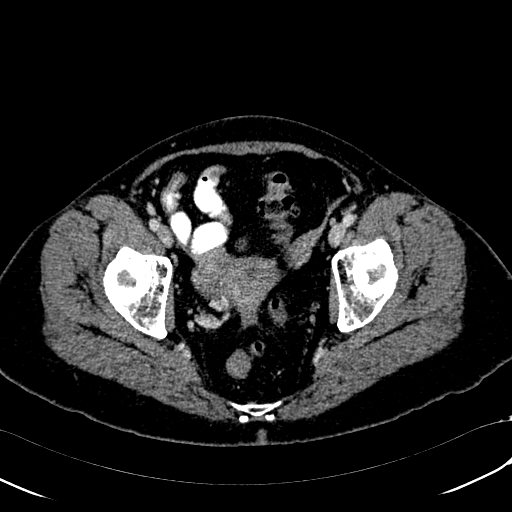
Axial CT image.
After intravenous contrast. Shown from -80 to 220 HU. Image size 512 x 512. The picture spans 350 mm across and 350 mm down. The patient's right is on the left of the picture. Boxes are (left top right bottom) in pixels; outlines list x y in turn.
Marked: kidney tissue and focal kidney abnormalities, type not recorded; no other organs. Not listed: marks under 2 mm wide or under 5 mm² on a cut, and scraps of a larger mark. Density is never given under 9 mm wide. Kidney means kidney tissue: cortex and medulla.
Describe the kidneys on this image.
No kidney is on this slice, which lies roughly 13 cm below the level of the kidneys.